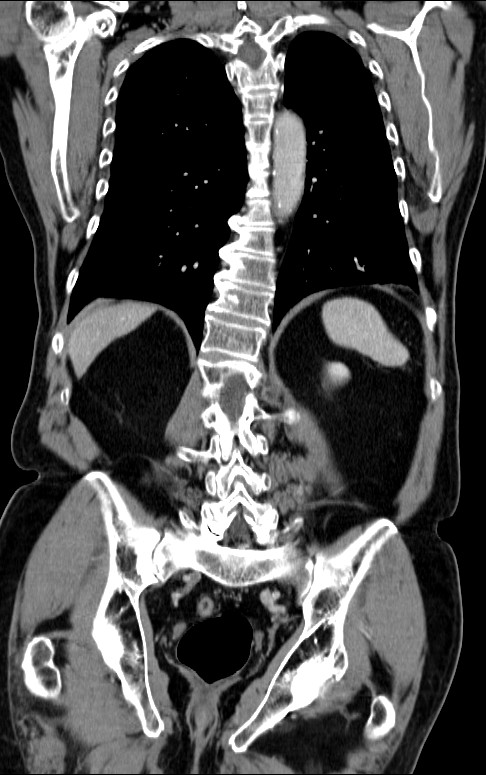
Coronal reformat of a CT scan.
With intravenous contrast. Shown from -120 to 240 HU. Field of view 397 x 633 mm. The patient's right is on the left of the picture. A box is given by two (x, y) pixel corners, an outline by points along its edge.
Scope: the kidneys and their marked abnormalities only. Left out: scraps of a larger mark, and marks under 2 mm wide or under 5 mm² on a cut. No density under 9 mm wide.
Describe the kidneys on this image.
No right kidney on this image. Left kidney (326, 361)-(352, 384).
No focal abnormality is marked in the left kidney on this image.